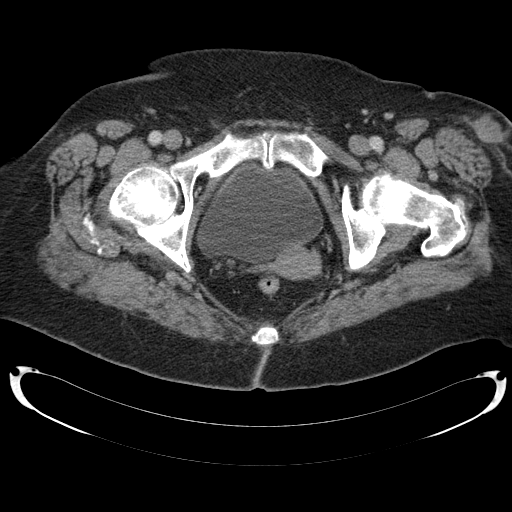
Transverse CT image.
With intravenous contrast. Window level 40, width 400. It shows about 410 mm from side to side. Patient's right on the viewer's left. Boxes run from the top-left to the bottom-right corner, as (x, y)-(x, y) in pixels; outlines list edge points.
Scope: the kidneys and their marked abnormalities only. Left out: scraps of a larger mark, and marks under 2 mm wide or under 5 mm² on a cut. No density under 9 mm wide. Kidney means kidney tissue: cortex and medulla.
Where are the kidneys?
The slice lies below the level of the kidney, by roughly 16 cm; no kidney tissue is cut.
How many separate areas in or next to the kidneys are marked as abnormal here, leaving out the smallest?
None.